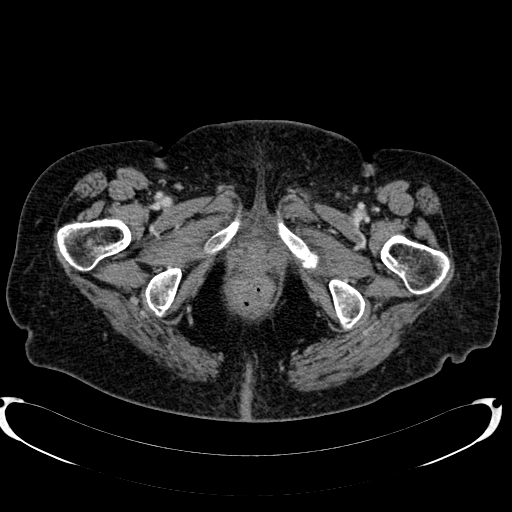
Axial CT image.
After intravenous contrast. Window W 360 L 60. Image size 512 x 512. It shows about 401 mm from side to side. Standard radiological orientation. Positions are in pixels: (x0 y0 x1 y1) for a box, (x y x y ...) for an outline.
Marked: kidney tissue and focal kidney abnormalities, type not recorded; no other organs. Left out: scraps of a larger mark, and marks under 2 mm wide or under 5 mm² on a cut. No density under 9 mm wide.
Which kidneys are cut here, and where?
This slice is about 18 cm below the level of the kidneys and shows no kidney.
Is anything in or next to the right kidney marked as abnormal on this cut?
No.
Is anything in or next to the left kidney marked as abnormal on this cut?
No.